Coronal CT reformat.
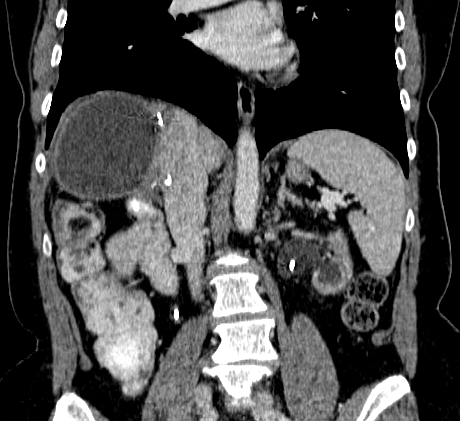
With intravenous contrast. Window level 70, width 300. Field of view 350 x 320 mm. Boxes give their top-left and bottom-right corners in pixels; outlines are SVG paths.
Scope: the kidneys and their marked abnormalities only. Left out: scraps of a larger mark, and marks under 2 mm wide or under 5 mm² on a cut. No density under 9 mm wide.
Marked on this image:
Right kidney tissue: outline M145 222L150 223L151 233L142 243L141 251L137 256L133 269L127 273H121L109 258L108 245L117 235L123 231H127L135 223Z. Left kidney tissue: outline M331 231H341L346 239L347 248L352 265V278L341 292H337L330 296H321L314 288L313 284V276L316 269L324 280H334L338 277V272L333 259V254L331 251H327V248L325 246L326 239Z.
No focal abnormality is marked in either kidney on this image.